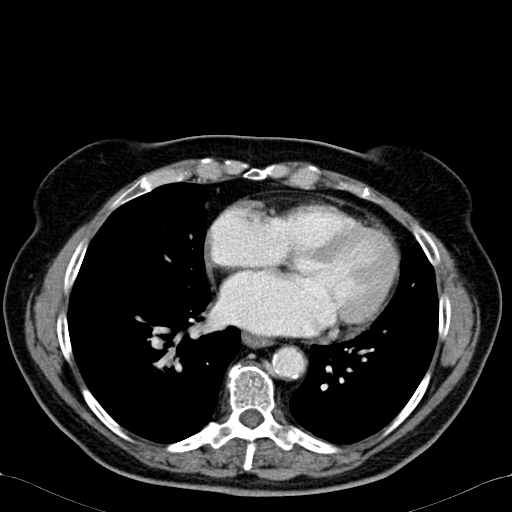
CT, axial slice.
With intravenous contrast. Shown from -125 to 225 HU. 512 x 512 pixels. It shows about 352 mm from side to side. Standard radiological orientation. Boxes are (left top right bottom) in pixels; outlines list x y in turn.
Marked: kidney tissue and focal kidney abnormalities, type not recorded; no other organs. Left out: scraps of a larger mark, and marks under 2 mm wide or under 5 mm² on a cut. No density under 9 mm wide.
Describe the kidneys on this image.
This slice is roughly 10 cm above the level of the kidney and shows no kidney.